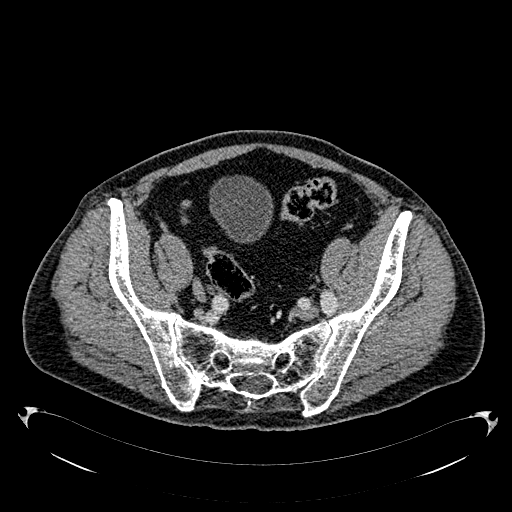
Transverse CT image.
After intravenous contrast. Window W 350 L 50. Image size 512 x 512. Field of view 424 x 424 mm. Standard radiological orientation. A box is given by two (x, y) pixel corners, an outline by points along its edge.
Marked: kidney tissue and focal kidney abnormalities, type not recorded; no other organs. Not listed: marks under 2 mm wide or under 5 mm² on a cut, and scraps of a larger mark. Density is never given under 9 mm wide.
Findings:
No kidney is on this slice, which lies roughly 10 cm below the level of the kidney.